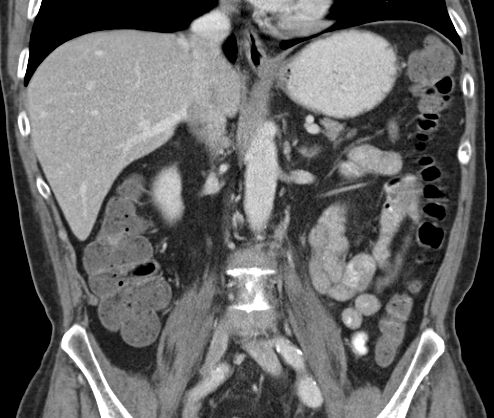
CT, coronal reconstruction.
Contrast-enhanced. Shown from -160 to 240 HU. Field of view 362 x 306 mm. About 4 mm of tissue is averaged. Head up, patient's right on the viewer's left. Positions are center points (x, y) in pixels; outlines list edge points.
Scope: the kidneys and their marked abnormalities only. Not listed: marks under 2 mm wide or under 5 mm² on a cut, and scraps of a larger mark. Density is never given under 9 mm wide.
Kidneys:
Right kidney tissue: outline (171, 166) (177, 170) (182, 187) (181, 192) (181, 201) (183, 204) (182, 213) (177, 217) (168, 217) (163, 214) (154, 198) (155, 180) (158, 178) (162, 171). No left kidney on this image.
No focal abnormality is marked in the right kidney on this image.